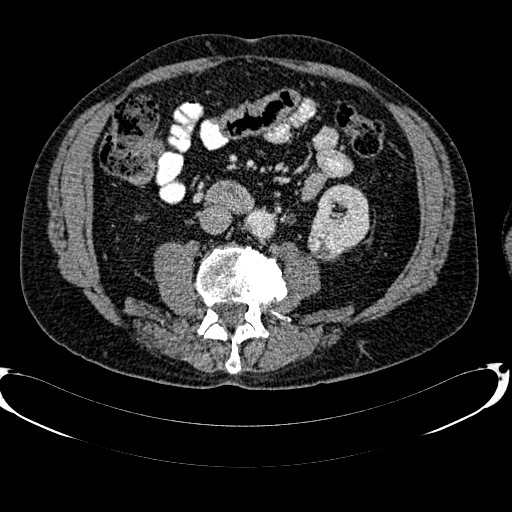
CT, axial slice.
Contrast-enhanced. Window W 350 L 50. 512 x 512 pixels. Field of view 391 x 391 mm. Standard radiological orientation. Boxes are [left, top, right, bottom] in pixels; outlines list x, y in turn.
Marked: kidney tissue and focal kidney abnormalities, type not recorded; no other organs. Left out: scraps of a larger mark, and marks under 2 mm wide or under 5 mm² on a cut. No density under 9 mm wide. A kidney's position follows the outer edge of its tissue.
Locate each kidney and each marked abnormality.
The right kidney ends at about this level. Left kidney tissue: outline [340, 185, 355, 187, 357, 190, 359, 190, 367, 199, 369, 212, 369, 227, 367, 233, 355, 246, 349, 247, 346, 250, 343, 250, 343, 244, 341, 242, 340, 235, 336, 231, 313, 231, 315, 214, 320, 210, 320, 202, 323, 194, 331, 187], at the level of its lower third.
28 by 24 mm abnormality of the left kidney, posteromedial part, outline [317, 230, 337, 231, 340, 234, 339, 237, 341, 238, 341, 241, 343, 243, 343, 250, 341, 251, 341, 254, 337, 259, 325, 261, 315, 256, 309, 249, 307, 244, 308, 237, 313, 231]; about 100 HU inside, darker than the nearby kidney tissue (about 130 HU).